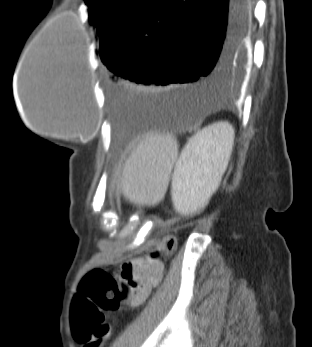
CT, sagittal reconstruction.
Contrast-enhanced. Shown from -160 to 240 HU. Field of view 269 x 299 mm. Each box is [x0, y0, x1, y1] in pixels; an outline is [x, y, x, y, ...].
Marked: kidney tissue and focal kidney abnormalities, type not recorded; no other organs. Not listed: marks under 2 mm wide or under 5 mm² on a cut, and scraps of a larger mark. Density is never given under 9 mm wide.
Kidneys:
Left kidney tissue: [169, 118, 237, 218].
No lesion is recorded in the left kidney on this cut.